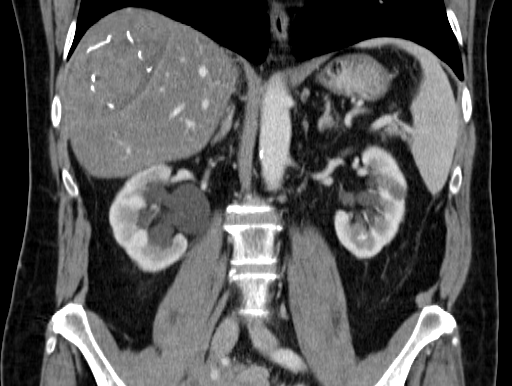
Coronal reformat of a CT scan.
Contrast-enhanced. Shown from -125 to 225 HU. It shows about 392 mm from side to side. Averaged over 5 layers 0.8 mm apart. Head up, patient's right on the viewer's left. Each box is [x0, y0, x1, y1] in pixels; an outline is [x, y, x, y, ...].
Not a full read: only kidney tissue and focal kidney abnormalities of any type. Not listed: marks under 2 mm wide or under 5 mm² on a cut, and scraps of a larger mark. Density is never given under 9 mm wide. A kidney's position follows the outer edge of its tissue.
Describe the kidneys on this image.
Right kidney [108, 162, 189, 274]. Left kidney tissue: outline [370, 147, 379, 147, 393, 156, 397, 162, 397, 165, 404, 175, 407, 186, 403, 187, 399, 184, 395, 183, 390, 185, 387, 189, 395, 201, 399, 201, 402, 198, 405, 198, 404, 217, 400, 223, 396, 235, 392, 241, 388, 245, 386, 245, 376, 256, 367, 261, 361, 261, 346, 249, 338, 239, 334, 225, 334, 218, 337, 211, 342, 210, 351, 214, 351, 221, 353, 223, 356, 221, 362, 221, 367, 227, 371, 221, 369, 218, 372, 216, 371, 214, 376, 212, 374, 207, 379, 197, 378, 190, 373, 181, 370, 171, 364, 166, 362, 161, 363, 152].
The left kidney has a focal abnormality of 16 x 13 mm, at [386, 182, 408, 202]; attenuation near 35 HU, darker than the nearby kidney tissue (about 105 HU).
No focal abnormality is marked in the right kidney on this image.